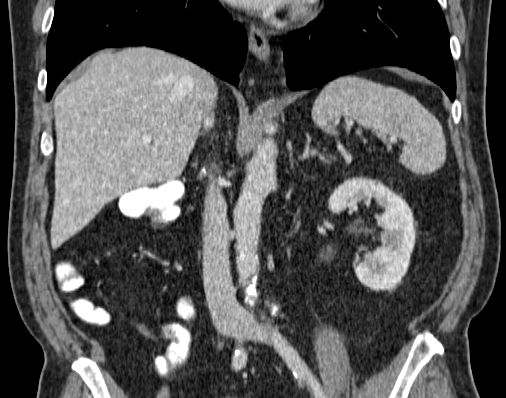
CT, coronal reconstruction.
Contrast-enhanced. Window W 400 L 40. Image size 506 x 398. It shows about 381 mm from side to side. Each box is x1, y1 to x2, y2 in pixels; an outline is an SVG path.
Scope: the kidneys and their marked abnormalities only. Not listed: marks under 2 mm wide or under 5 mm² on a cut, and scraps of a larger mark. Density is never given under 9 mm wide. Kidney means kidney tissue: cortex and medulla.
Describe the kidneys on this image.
The right renal fossa holds no kidney. Left kidney tissue: outline M352 177H369L371 179L381 181L390 189L399 193L407 201L410 211L412 213L414 229L416 231V240L414 242L412 254L410 256L407 272L401 280L400 284L391 291H386L384 289L382 291L369 289L359 280L355 273V262L362 260L368 253L372 252L381 243L380 235L383 231V228L380 225V219L383 215L384 210L373 199L369 202L359 201L357 203H352L342 213H331L328 209V201L334 189L343 181H346Z.
The left kidney shows no marked abnormality here.